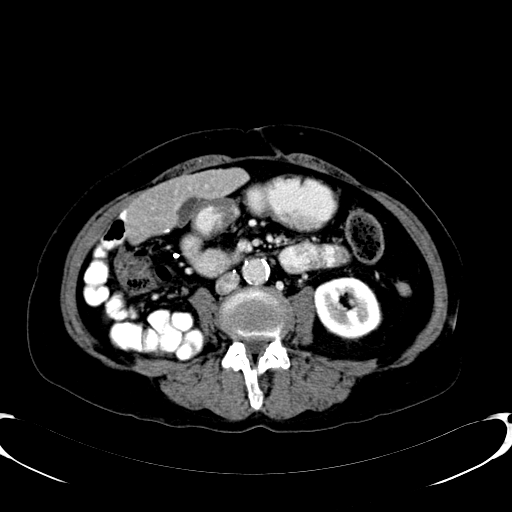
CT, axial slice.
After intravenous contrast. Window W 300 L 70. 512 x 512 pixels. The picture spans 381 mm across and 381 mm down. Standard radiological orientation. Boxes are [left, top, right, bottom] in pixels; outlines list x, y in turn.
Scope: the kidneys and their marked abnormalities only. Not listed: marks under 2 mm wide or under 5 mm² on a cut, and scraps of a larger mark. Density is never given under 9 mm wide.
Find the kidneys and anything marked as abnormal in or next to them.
The right kidney is absent. Left kidney tissue: [314, 276, 382, 339]; the slice crosses its lower third.
No focal lesion is recorded in the left kidney on this cut.